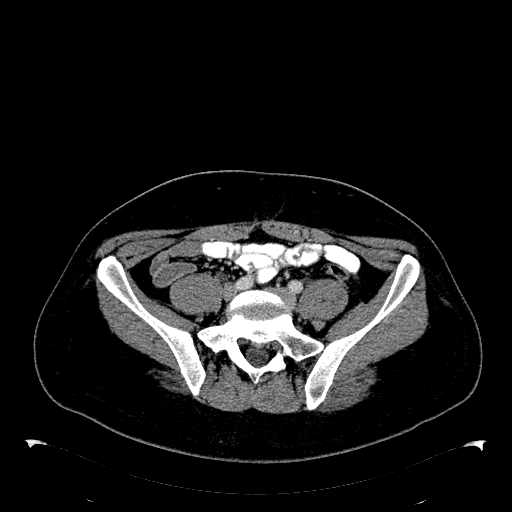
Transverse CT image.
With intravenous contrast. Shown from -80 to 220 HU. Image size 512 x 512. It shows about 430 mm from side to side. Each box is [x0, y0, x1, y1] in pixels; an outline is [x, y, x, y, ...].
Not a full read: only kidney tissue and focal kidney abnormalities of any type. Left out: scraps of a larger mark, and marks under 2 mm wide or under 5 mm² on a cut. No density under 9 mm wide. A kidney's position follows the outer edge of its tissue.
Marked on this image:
The slice lies below the level of the kidneys, by roughly 9 cm; no kidney tissue is cut.